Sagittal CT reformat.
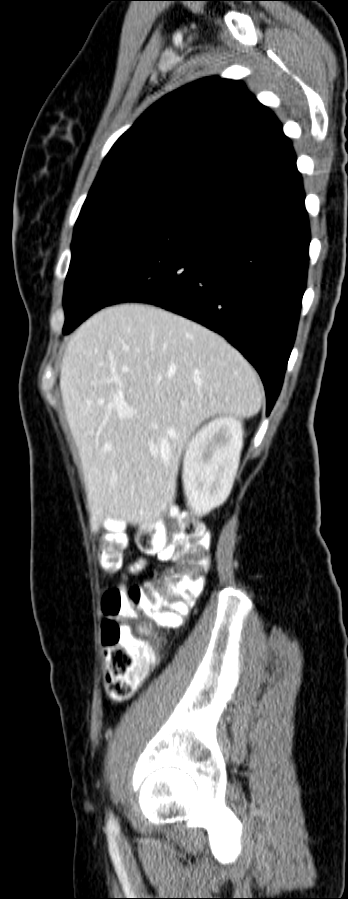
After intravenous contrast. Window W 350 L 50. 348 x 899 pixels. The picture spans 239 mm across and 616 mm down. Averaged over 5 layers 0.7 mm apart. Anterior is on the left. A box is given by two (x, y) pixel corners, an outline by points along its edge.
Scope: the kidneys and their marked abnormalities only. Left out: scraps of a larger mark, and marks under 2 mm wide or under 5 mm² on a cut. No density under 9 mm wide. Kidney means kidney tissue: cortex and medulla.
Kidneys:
The right renal parenchyma is at (181, 413)-(246, 519).
No focal lesion is recorded in the right kidney on this cut.